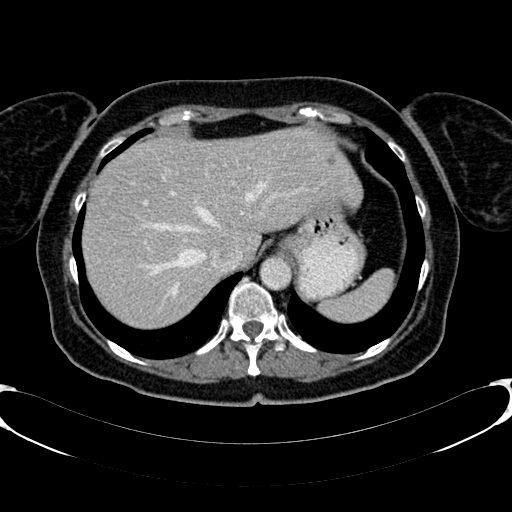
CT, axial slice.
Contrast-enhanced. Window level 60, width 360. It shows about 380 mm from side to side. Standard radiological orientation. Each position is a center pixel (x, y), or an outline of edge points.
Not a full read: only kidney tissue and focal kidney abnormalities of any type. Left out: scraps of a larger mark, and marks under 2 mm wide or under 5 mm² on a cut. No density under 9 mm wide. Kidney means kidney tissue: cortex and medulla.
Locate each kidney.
No kidney is on this slice, which lies about 5 cm above the level of the kidney.
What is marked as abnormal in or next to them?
None.